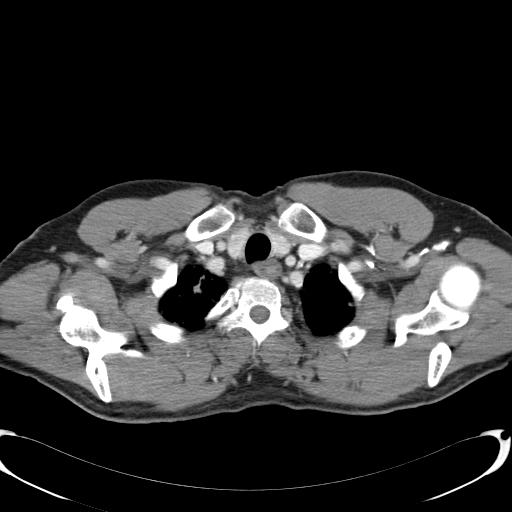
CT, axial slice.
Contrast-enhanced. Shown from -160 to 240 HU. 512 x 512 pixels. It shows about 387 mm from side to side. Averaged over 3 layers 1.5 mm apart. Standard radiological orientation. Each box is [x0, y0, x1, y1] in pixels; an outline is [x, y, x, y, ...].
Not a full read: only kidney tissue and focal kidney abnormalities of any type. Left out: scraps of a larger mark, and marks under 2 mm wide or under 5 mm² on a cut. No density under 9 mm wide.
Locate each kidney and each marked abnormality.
This slice is roughly 23 cm above the level of the kidney and shows no kidney.